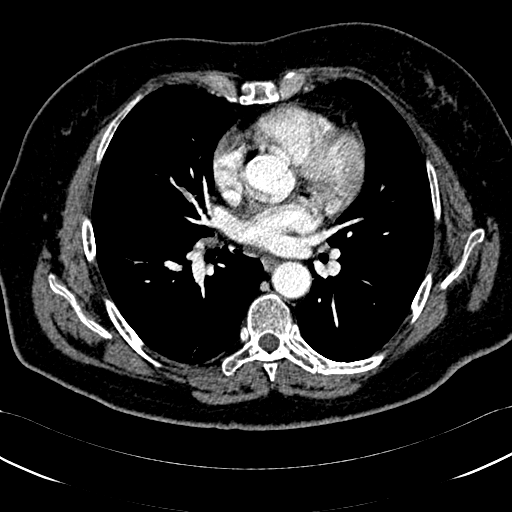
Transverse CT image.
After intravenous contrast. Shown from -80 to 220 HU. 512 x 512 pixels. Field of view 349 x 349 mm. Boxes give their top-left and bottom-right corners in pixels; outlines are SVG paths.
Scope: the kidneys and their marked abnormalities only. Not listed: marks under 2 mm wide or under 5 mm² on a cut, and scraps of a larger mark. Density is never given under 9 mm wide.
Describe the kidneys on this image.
No kidney is on this slice, which lies about 9 cm above the level of the kidneys.